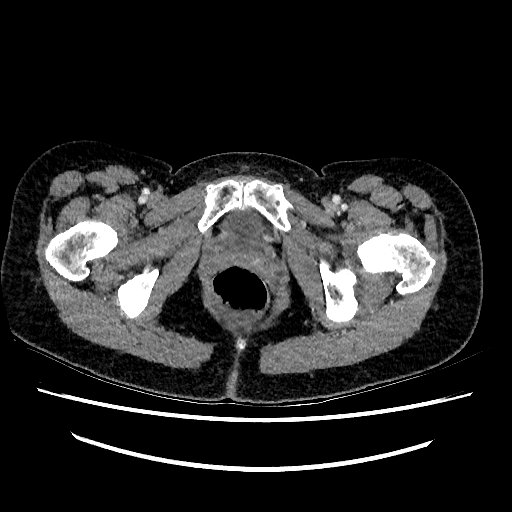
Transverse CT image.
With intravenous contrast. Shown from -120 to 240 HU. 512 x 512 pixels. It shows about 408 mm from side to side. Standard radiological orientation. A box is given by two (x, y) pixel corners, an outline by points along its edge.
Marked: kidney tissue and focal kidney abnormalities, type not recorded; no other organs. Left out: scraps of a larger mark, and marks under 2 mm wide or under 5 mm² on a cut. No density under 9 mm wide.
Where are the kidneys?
No kidney is on this slice, which lies roughly 21 cm below the level of the kidneys.
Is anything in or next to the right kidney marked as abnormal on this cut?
No.
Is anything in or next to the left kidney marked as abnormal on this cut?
No.